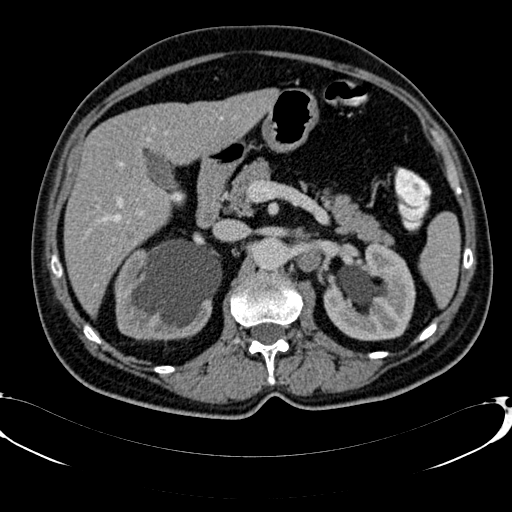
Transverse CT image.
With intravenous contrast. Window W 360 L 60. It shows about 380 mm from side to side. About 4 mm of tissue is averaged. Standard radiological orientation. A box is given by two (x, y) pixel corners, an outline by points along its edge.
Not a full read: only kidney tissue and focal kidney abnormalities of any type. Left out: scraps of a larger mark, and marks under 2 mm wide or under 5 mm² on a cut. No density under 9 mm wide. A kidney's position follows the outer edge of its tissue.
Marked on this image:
Right kidney tissue: outline (138, 250) (146, 251) (147, 258) (144, 270) (133, 288) (131, 296) (132, 300) (146, 313) (151, 315) (159, 315) (161, 320) (165, 324) (169, 326) (175, 326) (177, 328) (186, 326) (193, 321) (200, 308) (205, 302) (210, 301) (212, 307) (211, 313) (206, 323) (194, 335) (186, 339) (180, 340) (139, 340) (125, 334) (118, 327) (116, 321) (115, 287) (123, 265) (127, 259), at the level of its interpolar region. Left kidney tissue: outline (371, 244) (384, 245) (385, 247) (395, 251) (406, 261) (407, 266) (410, 269) (412, 278) (414, 279) (416, 295) (414, 313) (412, 314) (411, 321) (408, 324) (406, 331) (400, 337) (392, 338) (391, 340) (366, 341) (360, 340) (359, 338) (350, 337) (334, 325) (334, 323) (327, 315) (325, 307) (325, 294) (331, 286) (337, 287) (344, 296) (344, 298) (350, 300) (354, 308) (359, 313) (362, 314) (367, 314) (371, 310) (373, 298) (375, 296) (382, 296) (385, 293) (385, 284) (383, 279) (379, 276) (371, 275) (371, 273) (369, 272) (368, 264) (366, 263) (365, 249) (368, 247) (368, 245); the slice crosses its interpolar region.
No focal abnormality is marked in either kidney on this image.